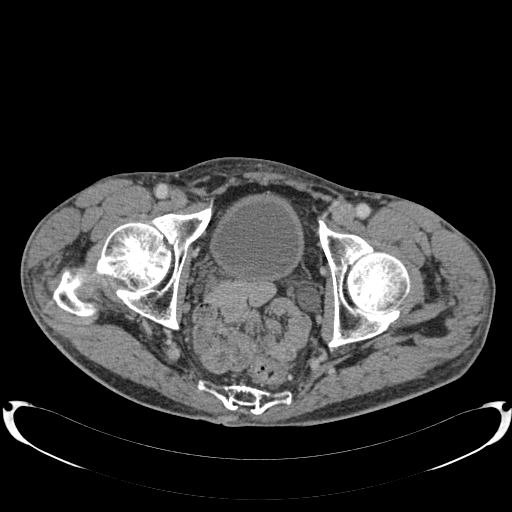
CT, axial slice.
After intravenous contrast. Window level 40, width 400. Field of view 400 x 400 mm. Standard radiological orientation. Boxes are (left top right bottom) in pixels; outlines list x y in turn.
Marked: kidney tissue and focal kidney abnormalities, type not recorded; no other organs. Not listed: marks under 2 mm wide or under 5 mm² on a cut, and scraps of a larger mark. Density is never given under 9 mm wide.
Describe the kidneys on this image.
This slice is roughly 14 cm below the level of the kidneys and shows no kidney.